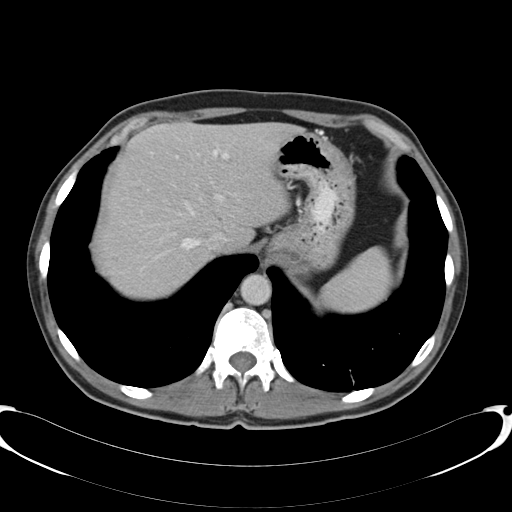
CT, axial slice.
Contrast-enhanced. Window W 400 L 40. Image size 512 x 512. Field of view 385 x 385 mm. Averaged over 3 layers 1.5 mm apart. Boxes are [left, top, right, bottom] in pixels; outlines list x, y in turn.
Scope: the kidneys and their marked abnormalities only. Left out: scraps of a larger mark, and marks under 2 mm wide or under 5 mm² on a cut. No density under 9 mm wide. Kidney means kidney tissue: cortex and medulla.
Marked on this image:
This slice is about 3 cm above the level of the kidneys and shows no kidney.